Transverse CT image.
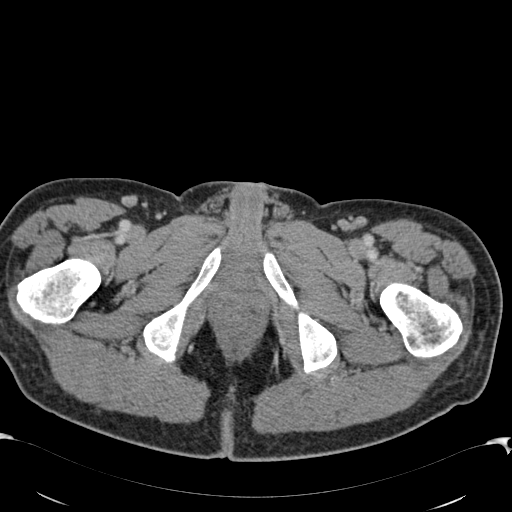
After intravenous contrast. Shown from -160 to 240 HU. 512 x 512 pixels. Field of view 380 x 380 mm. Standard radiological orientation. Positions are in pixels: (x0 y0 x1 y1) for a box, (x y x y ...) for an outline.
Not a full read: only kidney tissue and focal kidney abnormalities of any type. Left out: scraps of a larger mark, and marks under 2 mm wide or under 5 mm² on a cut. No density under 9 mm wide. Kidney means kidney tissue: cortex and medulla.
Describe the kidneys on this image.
No kidney is on this slice, which lies about 15 cm below the level of the kidneys.